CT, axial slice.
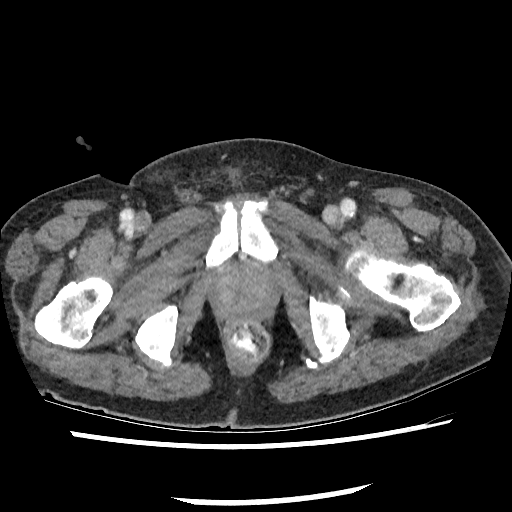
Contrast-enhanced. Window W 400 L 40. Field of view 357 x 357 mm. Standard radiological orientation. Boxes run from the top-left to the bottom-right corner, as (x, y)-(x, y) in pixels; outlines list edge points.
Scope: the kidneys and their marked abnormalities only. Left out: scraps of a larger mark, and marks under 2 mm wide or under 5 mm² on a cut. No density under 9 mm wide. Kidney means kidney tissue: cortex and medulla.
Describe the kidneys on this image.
The slice lies below the level of the kidneys, by roughly 14 cm; no kidney tissue is cut.